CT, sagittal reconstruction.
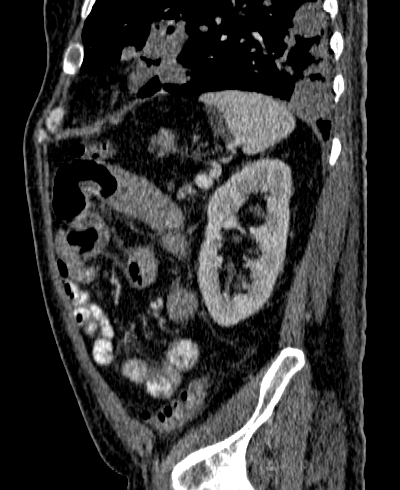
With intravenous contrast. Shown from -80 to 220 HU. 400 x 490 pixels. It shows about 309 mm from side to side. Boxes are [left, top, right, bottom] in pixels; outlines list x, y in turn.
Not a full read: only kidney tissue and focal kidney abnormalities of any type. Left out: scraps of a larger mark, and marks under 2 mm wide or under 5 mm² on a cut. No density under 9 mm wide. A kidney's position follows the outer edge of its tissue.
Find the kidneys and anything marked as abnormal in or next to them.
Left kidney [196, 156, 294, 331].
No focal abnormality is marked in the left kidney on this image.